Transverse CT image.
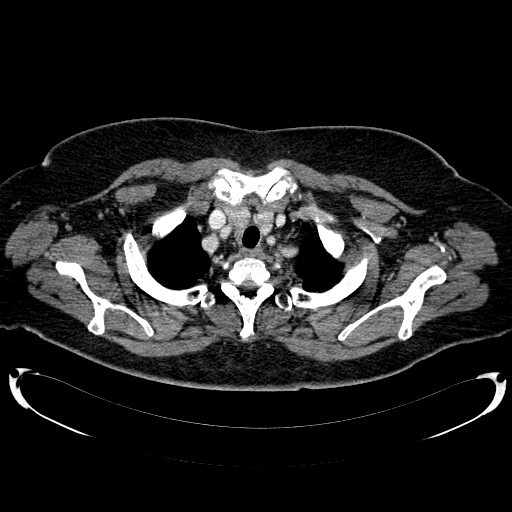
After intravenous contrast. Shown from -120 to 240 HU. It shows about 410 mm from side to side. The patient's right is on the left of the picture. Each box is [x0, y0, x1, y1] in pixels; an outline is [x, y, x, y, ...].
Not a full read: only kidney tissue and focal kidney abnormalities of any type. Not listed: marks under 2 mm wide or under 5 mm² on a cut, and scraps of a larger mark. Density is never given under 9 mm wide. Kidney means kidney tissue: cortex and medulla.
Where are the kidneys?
The slice lies above the level of the kidney, by about 30 cm; no kidney tissue is cut.
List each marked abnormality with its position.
None.